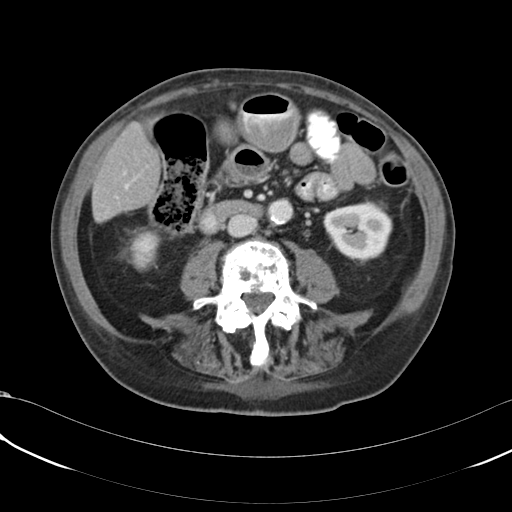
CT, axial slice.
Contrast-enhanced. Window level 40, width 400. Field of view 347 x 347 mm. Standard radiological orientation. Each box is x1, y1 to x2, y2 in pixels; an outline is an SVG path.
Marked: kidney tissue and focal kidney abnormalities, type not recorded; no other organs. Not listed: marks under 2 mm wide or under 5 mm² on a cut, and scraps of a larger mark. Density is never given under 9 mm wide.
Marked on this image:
Right kidney tissue: outline M143 232H155L159 236V245L158 249L156 250V257L153 264L151 266L146 267L145 269H140L134 263L133 242L136 240L137 236L140 233Z, at the level of its lower third. Left kidney tissue: outline M367 202L370 204L376 205L380 210L384 211L391 218V233L388 237L387 245L385 246L384 251L381 254L373 258H368L367 260H359L358 258H351L347 255L342 254L336 248L331 236L326 230L325 217L328 212L337 210L338 208L353 207L354 205L366 204Z.
No abnormality is recorded in either kidney on this cut.